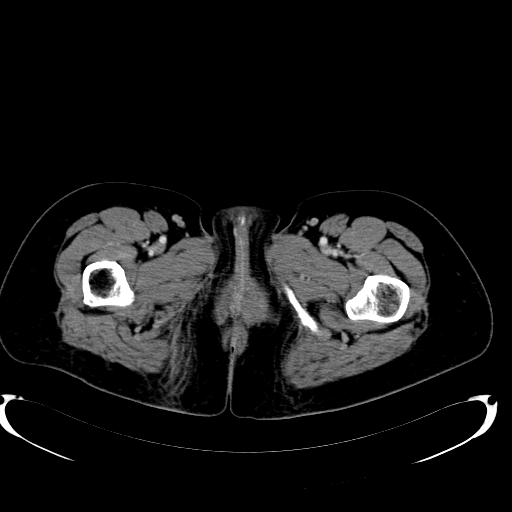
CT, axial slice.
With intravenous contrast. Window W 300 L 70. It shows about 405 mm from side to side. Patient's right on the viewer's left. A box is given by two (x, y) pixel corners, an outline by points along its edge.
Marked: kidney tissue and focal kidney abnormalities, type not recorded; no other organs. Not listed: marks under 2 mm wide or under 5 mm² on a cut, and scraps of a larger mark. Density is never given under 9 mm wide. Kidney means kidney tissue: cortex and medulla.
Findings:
This slice is roughly 24 cm below the level of the kidney and shows no kidney.